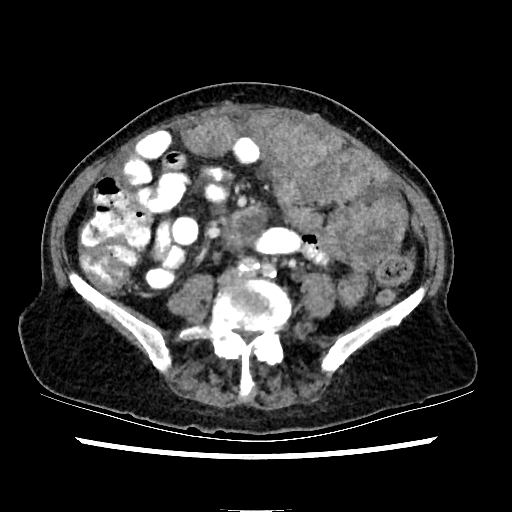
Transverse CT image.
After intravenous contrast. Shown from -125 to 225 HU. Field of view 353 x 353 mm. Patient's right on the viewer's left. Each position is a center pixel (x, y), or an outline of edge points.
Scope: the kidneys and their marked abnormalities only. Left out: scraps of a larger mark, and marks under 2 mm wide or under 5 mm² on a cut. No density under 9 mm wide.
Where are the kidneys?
The slice lies below the level of the kidneys, by roughly 3 cm; no kidney tissue is cut.
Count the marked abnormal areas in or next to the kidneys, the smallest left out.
None.